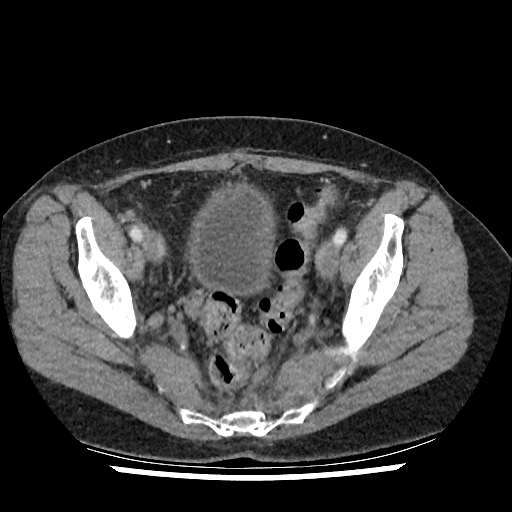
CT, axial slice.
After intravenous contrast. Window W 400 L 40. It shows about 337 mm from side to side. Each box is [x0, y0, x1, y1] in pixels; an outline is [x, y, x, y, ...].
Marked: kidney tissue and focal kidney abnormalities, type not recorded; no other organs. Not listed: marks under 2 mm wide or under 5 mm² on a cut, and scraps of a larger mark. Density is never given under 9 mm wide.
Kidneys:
This slice is roughly 13 cm below the level of the kidneys and shows no kidney.